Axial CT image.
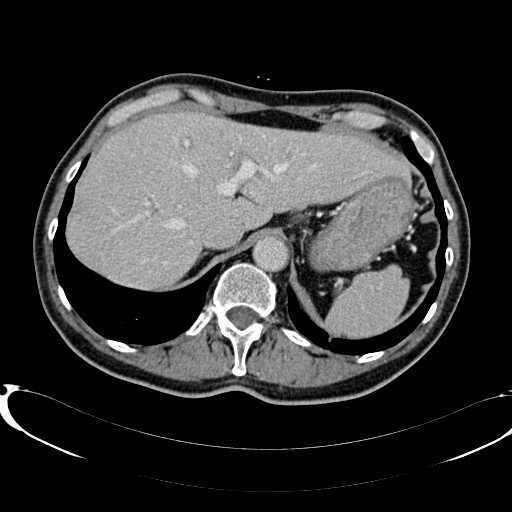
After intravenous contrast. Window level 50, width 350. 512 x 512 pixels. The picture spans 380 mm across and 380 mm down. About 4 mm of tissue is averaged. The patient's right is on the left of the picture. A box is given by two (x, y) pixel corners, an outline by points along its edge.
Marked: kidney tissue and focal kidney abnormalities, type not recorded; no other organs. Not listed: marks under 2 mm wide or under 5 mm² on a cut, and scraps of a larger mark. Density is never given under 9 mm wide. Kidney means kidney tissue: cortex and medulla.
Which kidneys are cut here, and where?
No kidney is on this slice, which lies roughly 5 cm above the level of the kidney.
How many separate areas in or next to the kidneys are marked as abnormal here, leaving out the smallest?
None.